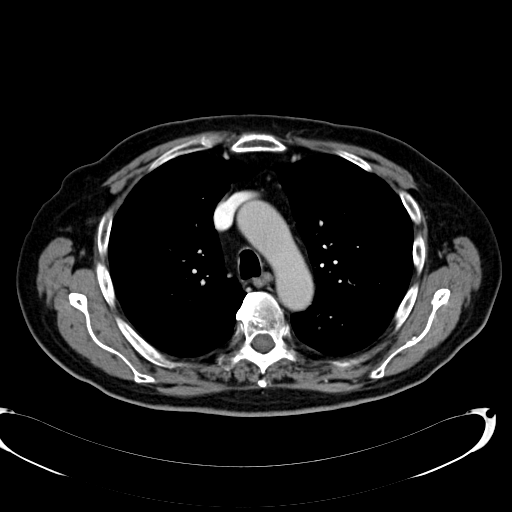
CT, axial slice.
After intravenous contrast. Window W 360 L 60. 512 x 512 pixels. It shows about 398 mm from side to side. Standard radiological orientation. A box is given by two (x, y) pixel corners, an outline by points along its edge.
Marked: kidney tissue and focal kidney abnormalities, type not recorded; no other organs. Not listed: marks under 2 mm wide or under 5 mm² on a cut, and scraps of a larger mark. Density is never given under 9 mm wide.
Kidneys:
The slice lies above the level of the kidneys, by roughly 18 cm; no kidney tissue is cut.